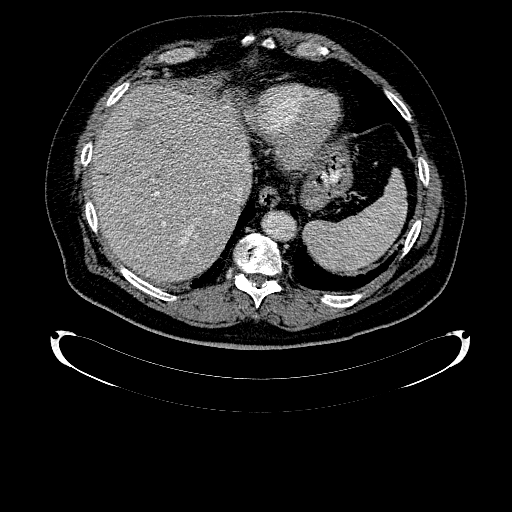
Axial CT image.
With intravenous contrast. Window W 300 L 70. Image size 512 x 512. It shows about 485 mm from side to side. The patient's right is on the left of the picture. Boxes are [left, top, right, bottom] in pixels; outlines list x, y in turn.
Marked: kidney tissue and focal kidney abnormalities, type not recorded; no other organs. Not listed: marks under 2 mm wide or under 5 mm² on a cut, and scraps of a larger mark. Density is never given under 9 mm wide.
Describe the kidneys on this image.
This slice is about 5 cm above the level of the kidneys and shows no kidney.